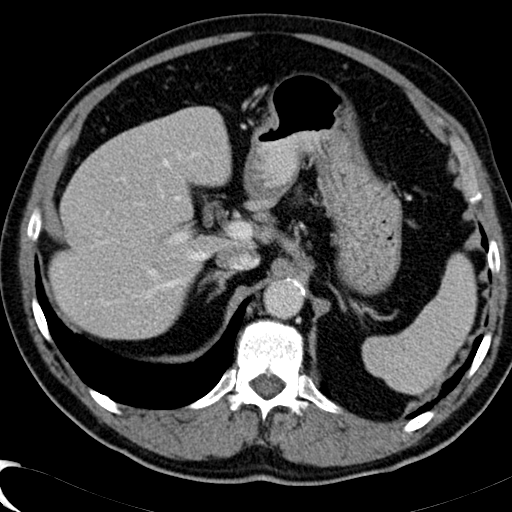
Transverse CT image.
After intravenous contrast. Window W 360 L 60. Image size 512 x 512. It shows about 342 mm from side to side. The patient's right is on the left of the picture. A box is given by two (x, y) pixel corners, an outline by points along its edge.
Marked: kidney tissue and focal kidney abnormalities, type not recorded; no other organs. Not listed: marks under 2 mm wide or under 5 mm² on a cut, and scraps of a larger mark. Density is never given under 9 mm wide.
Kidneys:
No kidney is on this slice, which lies less than 3 cm above the level of the kidneys.